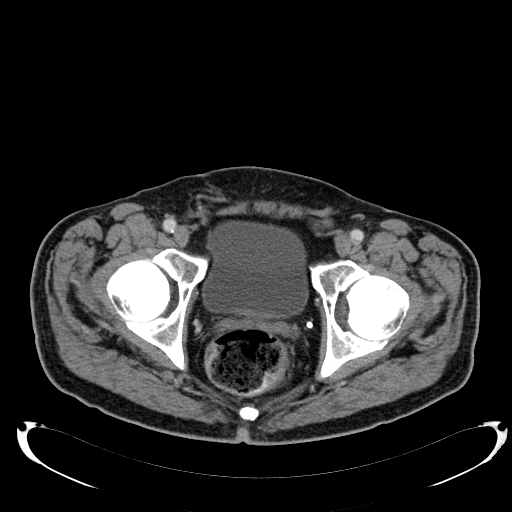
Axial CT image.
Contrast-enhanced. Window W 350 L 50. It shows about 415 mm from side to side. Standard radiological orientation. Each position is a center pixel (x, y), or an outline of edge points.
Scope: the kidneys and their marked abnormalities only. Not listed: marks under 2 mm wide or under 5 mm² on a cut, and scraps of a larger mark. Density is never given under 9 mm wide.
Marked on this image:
This slice is roughly 16 cm below the level of the kidneys and shows no kidney.